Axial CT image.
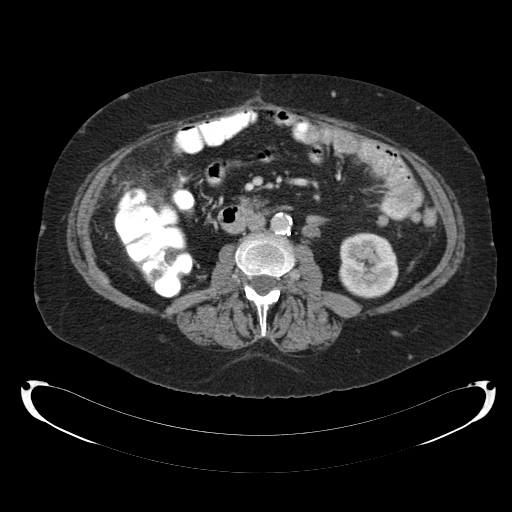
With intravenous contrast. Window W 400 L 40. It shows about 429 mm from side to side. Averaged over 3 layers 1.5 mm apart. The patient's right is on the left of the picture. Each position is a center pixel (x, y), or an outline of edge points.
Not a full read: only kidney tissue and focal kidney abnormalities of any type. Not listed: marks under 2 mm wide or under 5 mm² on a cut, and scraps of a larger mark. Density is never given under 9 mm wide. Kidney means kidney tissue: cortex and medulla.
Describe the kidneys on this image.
No right kidney on this image. Left kidney tissue: outline (360, 233) (368, 233) (381, 236) (390, 243) (396, 255) (399, 274) (397, 275) (396, 282) (393, 288) (382, 296) (362, 297) (354, 295) (350, 291) (348, 291) (341, 282) (339, 274) (341, 263) (343, 262) (340, 257) (341, 243) (348, 236); the slice crosses its lower pole.
No focal abnormality is marked in the left kidney on this image.